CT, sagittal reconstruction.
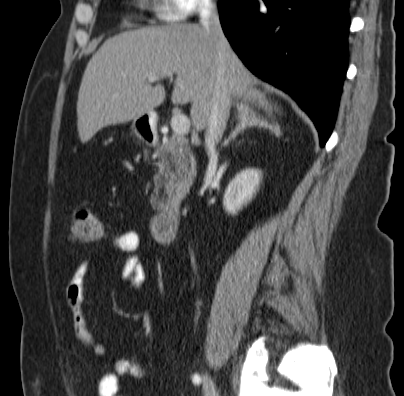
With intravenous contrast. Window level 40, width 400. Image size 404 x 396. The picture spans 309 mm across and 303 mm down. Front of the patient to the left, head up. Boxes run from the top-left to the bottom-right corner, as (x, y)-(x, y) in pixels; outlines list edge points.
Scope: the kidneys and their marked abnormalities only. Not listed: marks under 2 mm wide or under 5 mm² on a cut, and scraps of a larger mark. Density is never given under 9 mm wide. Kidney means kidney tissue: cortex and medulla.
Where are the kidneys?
The right renal parenchyma is at (221, 166)-(264, 216).
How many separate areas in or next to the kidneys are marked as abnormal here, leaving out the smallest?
None.
No abnormality is recorded in the right kidney on this cut.